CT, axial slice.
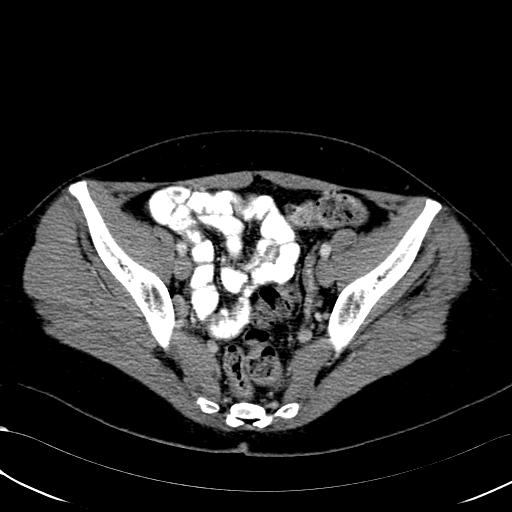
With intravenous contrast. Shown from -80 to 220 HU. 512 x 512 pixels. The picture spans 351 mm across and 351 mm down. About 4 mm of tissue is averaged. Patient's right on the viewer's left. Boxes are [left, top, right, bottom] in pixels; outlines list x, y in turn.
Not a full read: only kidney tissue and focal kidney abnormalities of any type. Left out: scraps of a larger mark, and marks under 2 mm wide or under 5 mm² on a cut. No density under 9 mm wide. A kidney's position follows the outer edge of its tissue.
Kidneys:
This slice is about 12 cm below the level of the kidneys and shows no kidney.